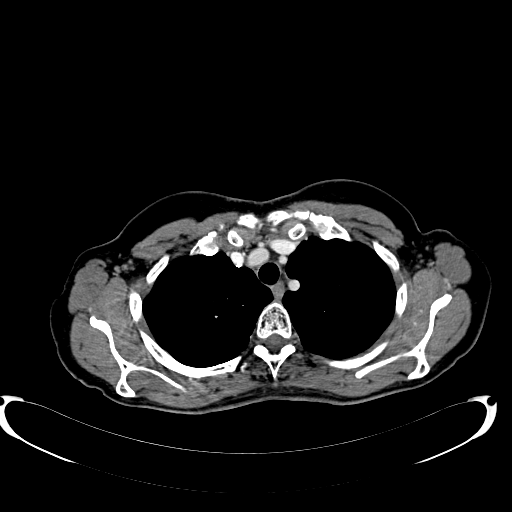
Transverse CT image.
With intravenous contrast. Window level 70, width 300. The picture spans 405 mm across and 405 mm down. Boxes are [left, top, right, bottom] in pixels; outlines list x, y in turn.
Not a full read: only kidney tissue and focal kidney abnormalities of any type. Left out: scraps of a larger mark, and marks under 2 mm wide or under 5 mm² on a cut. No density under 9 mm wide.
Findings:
No kidney is on this slice, which lies about 22 cm above the level of the kidney.